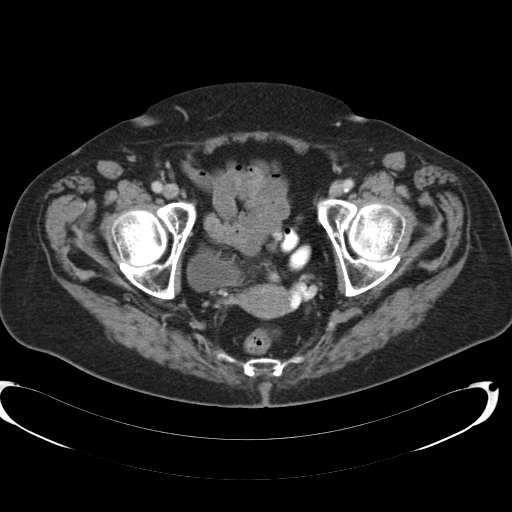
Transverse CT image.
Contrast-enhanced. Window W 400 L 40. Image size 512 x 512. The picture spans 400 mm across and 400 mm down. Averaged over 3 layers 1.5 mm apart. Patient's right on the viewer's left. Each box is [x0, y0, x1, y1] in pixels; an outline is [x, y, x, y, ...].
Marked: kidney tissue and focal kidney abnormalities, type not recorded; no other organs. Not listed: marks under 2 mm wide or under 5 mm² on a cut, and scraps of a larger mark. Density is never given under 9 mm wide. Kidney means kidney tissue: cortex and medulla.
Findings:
This slice is roughly 12 cm below the level of the kidneys and shows no kidney.